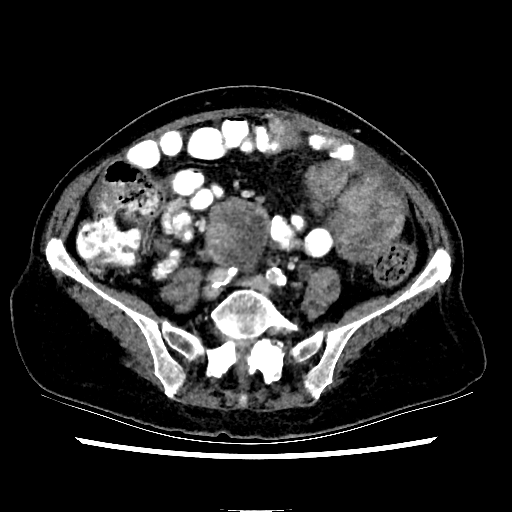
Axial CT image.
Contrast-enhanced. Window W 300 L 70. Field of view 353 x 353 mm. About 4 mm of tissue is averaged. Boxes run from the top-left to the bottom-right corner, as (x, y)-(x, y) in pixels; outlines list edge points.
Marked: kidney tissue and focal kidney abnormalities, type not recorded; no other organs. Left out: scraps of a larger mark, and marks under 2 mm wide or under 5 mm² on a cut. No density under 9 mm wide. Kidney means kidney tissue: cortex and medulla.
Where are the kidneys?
The slice lies below the level of the kidneys, by roughly 4 cm; no kidney tissue is cut.
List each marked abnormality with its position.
None.